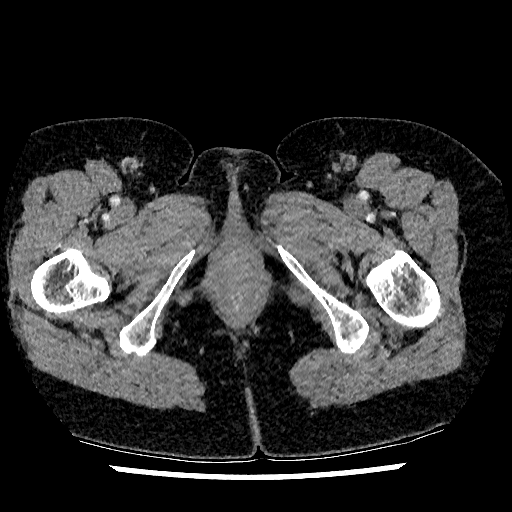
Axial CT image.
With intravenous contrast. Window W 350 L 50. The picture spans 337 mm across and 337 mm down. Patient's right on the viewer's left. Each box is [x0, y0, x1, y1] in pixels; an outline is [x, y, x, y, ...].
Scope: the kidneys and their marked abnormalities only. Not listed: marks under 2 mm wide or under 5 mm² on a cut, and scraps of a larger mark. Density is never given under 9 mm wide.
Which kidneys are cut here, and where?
This slice is about 23 cm below the level of the kidneys and shows no kidney.
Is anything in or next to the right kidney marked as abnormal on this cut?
No.
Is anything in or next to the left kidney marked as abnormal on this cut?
No.